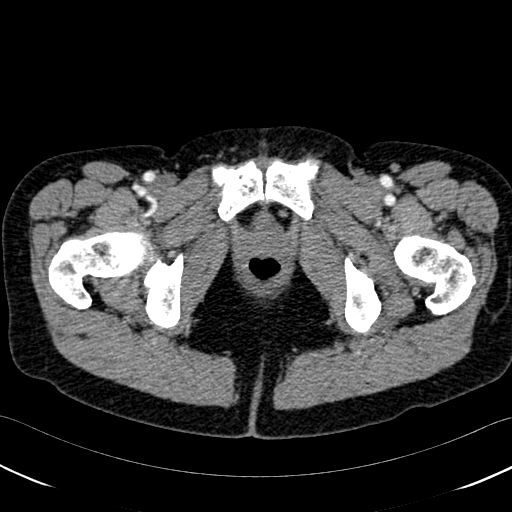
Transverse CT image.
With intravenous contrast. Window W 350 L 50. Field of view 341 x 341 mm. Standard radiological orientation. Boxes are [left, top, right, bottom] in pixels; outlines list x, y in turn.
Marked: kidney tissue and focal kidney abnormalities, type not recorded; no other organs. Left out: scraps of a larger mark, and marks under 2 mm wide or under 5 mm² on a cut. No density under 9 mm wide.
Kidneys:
This slice is roughly 21 cm below the level of the kidneys and shows no kidney.